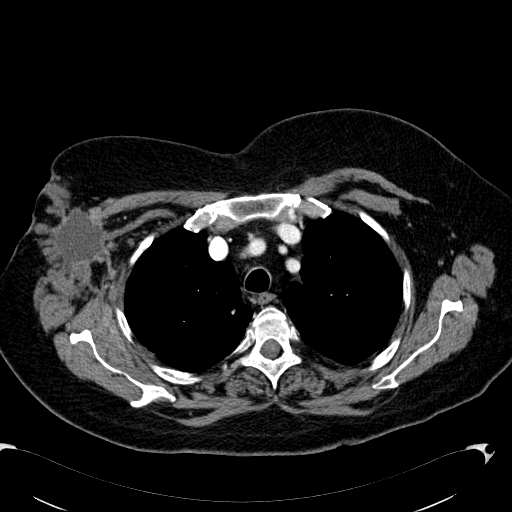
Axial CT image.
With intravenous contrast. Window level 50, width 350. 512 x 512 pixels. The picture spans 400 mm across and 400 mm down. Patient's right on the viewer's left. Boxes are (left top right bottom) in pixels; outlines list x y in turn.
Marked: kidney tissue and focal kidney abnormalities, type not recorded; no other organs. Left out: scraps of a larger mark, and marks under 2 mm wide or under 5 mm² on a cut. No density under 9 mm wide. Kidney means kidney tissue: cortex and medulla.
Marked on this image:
This slice is roughly 20 cm above the level of the kidneys and shows no kidney.